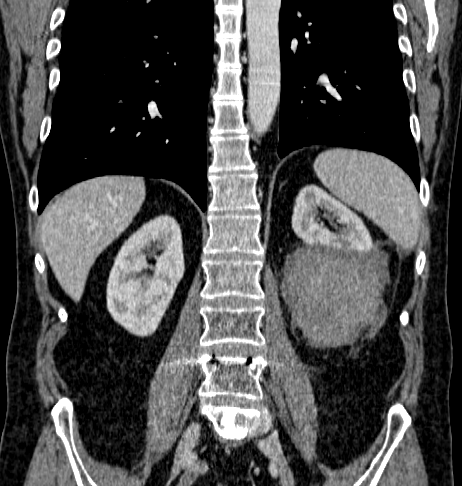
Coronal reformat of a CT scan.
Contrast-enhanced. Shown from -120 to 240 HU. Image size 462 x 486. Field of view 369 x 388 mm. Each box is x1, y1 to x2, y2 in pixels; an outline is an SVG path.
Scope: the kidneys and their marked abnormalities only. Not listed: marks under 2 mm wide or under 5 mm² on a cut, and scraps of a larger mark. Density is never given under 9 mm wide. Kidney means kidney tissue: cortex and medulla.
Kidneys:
Right kidney tissue: outline M162 214H169L171 216H174L176 221L180 225L182 248L184 250V274L181 277L180 282L176 286L169 306L167 307L164 315L161 318V321L157 326L155 332L151 336H135L128 332L119 323H117L109 312L107 306V282L112 267L115 263L117 254L126 240L135 231H138L145 223L150 220H153L156 216H160Z. Left kidney tissue: outline M304 186H319L327 193H329L332 197H334L338 201H340L350 208L358 216L365 225L367 230L369 231L371 241L376 244L379 249L369 250L367 252H357L347 246V240L344 238L333 239L332 240L335 244H329L327 242H315L313 244H305L302 242L294 231L292 221L296 197Z.
- Focal lesion of the left kidney, 93 x 92 mm, outline M335 238L347 239V245L358 252H366L368 250H381L386 256V270L383 275V303L385 306L386 315L384 318L385 320L381 324L380 328L374 330L377 332H375L373 336H366V334L363 331H362L357 335L356 338L353 339L354 341L349 344H344L336 347L315 346L300 330L299 326L294 324L293 313L283 297L286 261L293 258L302 244H312L314 242H328L330 244H337H338L332 239Z; attenuation near 55 HU, lower than the kidney tissue beside it (about 120 HU).
- Focal lesion of the left kidney, at x1=313 y1=230 x2=319 y2=235; only its edge is cut here.
No focal lesion is recorded in the right kidney on this cut.